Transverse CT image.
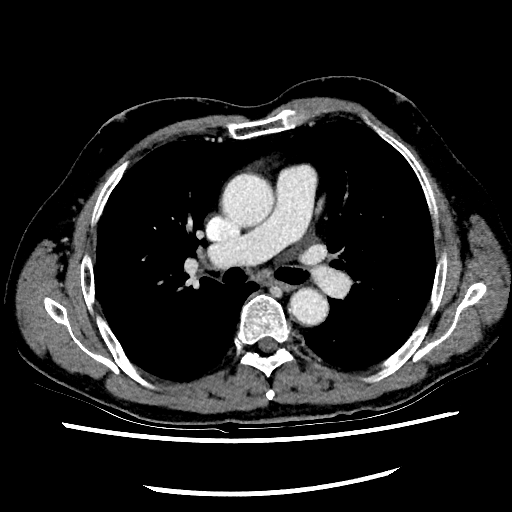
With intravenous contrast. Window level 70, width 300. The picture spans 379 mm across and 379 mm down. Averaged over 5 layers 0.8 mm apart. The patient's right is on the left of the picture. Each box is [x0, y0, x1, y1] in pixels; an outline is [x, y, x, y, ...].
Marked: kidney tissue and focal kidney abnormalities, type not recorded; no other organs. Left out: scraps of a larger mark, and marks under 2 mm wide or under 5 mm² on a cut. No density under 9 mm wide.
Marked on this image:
This slice is roughly 16 cm above the level of the kidneys and shows no kidney.